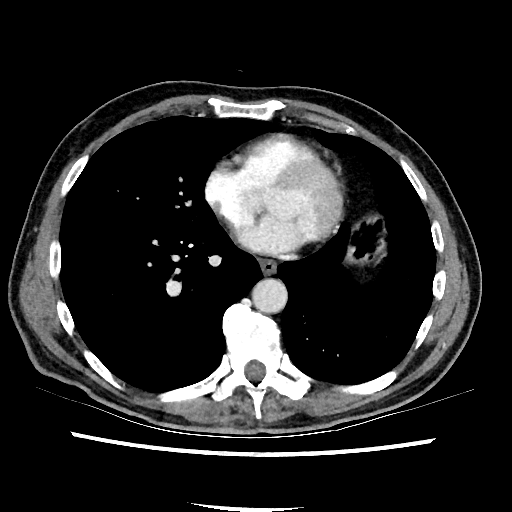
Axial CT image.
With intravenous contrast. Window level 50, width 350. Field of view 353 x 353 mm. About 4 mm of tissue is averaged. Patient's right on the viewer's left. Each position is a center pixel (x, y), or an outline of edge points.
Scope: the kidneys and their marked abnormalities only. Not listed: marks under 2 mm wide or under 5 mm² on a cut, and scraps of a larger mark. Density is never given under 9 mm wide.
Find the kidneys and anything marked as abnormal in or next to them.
No kidney is on this slice, which lies roughly 7 cm above the level of the kidneys.